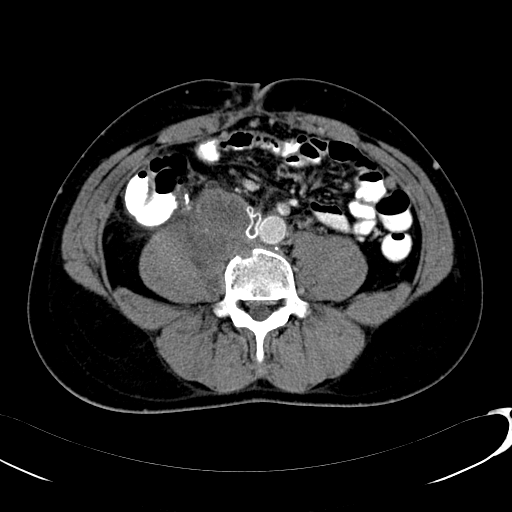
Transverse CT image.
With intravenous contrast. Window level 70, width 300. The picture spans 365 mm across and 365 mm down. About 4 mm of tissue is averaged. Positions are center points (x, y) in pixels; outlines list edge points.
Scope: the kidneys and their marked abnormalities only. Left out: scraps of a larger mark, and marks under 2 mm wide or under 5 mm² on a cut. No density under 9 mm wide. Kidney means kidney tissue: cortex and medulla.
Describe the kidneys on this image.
This slice is about 3 cm below the level of the kidneys and shows no kidney.